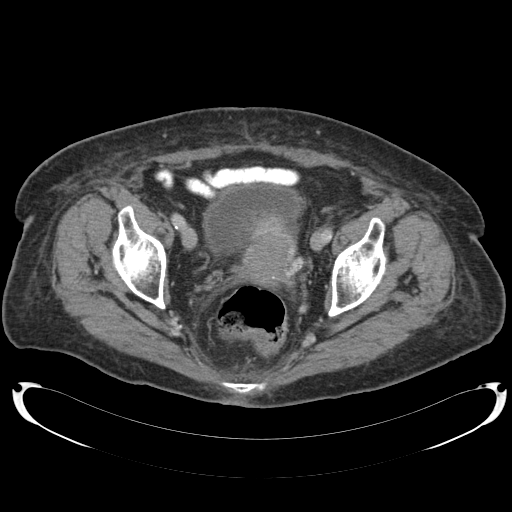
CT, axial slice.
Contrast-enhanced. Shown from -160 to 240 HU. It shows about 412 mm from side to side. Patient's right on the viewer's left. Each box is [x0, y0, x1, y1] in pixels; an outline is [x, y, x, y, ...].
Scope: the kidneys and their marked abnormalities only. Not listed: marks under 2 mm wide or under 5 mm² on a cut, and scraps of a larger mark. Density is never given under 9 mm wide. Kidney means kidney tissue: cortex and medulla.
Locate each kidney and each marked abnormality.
This slice is about 13 cm below the level of the kidneys and shows no kidney.